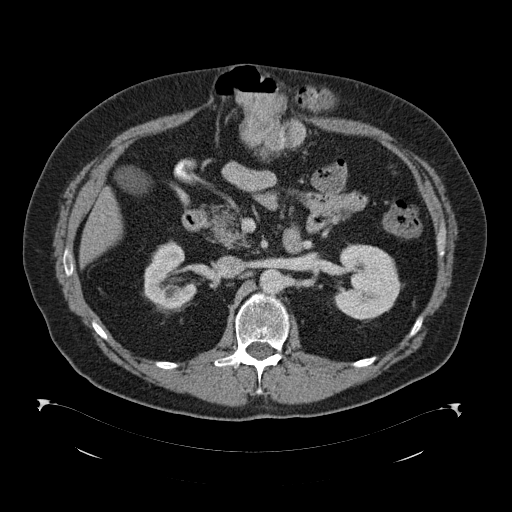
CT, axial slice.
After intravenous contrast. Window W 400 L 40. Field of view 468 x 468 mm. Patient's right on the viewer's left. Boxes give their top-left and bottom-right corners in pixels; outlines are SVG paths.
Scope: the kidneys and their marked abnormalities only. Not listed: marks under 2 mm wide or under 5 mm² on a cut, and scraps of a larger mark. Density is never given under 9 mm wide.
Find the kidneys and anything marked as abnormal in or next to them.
Right kidney x1=142 y1=241 x2=197 y2=311. The left renal parenchyma is at x1=333 y1=243 x2=402 y2=322, at the level of its mid portion.
No focal abnormality is recorded in either kidney on this cut.